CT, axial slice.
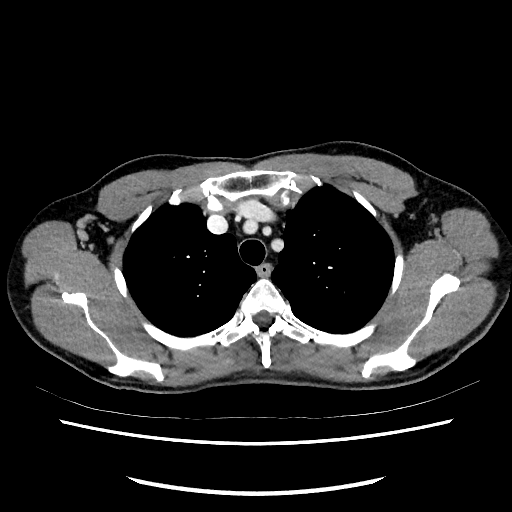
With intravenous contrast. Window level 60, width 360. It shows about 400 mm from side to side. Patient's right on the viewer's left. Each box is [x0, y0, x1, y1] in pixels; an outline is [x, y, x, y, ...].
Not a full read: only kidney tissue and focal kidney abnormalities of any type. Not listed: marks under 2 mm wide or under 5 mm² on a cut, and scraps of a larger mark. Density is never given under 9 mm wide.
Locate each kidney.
The slice lies above the level of the kidneys, by roughly 24 cm; no kidney tissue is cut.
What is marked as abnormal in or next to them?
None.